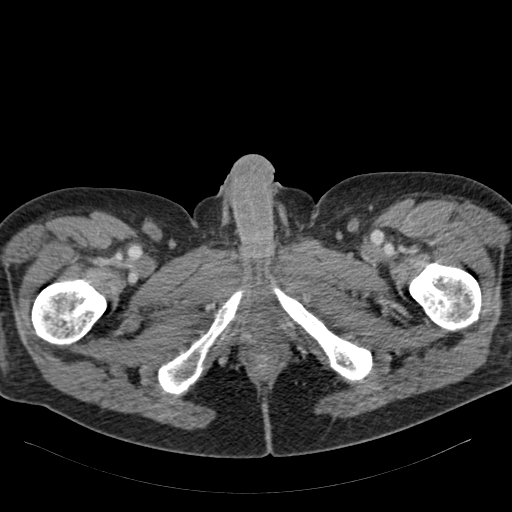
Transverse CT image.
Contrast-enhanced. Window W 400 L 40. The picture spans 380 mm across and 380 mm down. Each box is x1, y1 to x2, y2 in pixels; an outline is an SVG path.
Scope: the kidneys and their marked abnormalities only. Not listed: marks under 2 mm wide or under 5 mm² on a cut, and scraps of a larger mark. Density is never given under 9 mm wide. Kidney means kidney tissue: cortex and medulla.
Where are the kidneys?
No kidney is on this slice, which lies roughly 22 cm below the level of the kidneys.
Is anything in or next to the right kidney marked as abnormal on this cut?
No.
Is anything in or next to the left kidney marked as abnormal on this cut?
No.